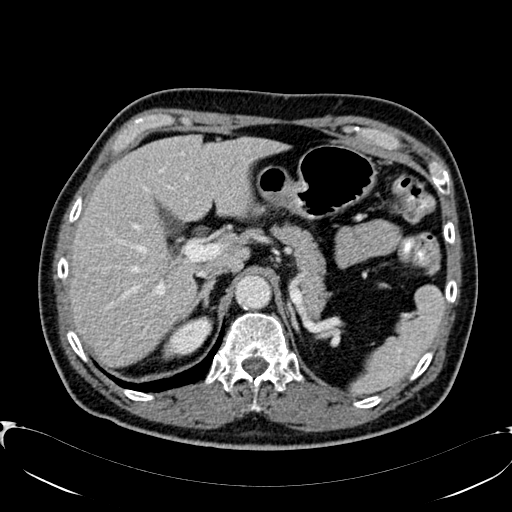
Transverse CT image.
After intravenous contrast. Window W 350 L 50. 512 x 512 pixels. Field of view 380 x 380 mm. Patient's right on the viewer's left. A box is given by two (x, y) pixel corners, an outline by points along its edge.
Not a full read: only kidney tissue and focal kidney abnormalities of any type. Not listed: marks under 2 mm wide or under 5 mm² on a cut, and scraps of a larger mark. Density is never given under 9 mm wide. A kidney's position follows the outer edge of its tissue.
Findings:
Right kidney tissue: outline (196, 321) (207, 321) (210, 323) (211, 330) (205, 340) (192, 352) (186, 354) (175, 354) (169, 356) (166, 352) (166, 346) (170, 341) (171, 335) (174, 331) (186, 324); the slice crosses its upper third. The left kidney is not seen on this cut.
The right kidney shows no marked focal lesion here.